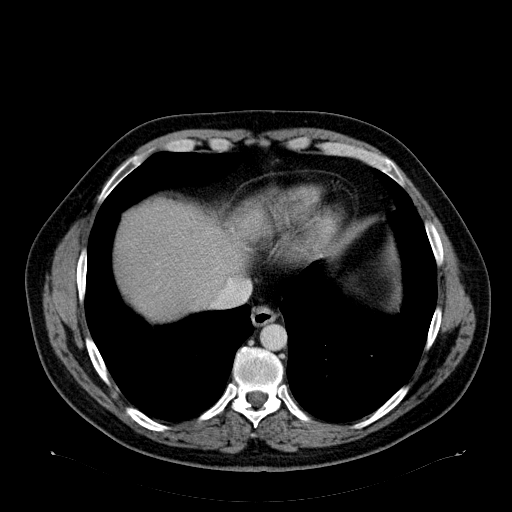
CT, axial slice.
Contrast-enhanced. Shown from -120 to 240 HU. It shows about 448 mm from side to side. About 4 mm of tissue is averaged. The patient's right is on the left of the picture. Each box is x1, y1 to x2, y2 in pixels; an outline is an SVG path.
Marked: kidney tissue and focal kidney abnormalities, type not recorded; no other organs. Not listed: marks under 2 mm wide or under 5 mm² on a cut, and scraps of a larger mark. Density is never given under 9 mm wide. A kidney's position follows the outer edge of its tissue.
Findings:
The slice lies above the level of the kidneys, by roughly 7 cm; no kidney tissue is cut.